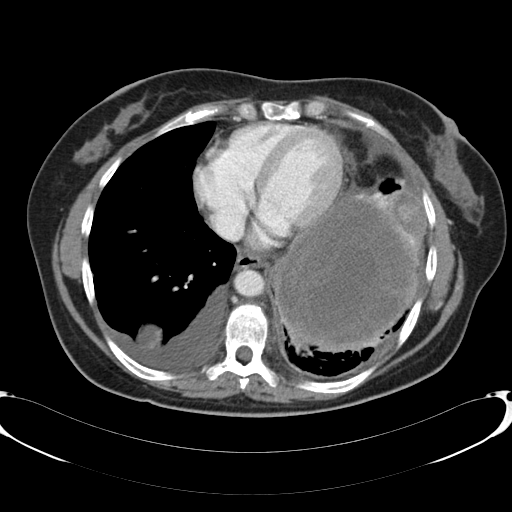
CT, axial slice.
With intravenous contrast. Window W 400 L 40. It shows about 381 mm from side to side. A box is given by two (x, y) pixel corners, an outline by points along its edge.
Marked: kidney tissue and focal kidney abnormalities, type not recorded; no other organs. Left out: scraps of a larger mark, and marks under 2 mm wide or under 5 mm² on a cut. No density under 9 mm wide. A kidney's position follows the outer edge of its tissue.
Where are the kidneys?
No kidney is on this slice, which lies about 6 cm above the level of the kidneys.
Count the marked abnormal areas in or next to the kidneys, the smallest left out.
None.